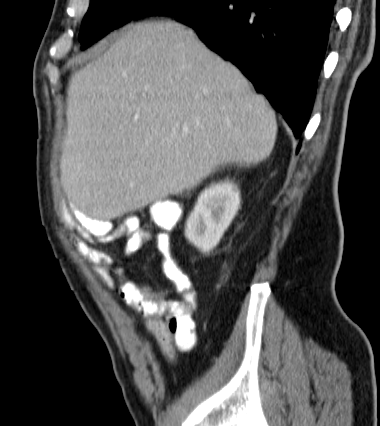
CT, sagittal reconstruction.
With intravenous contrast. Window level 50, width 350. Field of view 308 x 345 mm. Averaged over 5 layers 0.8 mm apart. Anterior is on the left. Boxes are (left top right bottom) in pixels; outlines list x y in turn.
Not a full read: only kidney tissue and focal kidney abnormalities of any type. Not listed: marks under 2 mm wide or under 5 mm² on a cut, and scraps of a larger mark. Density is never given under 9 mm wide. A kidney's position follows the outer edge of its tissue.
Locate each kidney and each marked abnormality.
The right renal parenchyma is at (183 180 243 255).
The right kidney shows no marked lesion here.